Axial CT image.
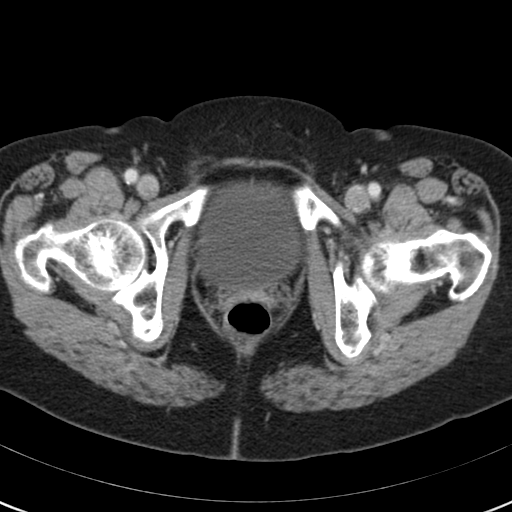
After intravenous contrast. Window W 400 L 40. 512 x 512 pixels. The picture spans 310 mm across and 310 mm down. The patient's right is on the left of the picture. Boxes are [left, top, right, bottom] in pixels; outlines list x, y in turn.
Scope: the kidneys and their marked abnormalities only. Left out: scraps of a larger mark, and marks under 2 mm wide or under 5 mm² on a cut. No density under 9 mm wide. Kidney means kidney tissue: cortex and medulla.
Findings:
This slice is about 21 cm below the level of the kidneys and shows no kidney.